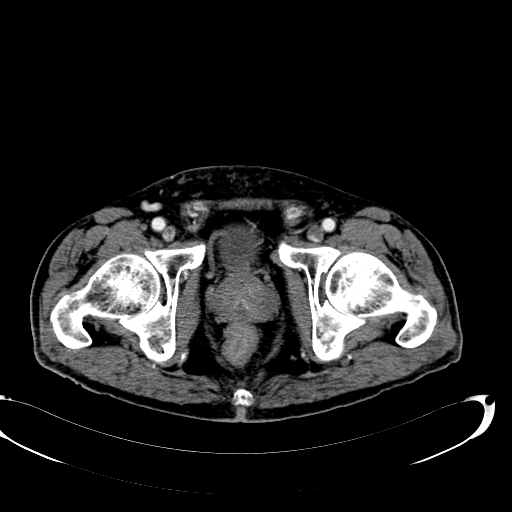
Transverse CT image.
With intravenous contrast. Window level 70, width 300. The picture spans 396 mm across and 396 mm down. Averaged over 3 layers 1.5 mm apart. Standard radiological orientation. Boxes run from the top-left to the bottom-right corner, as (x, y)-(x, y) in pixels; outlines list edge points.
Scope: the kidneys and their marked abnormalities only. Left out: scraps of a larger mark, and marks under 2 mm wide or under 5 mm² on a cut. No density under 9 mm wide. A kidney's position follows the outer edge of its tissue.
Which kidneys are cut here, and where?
No kidney is on this slice, which lies about 17 cm below the level of the kidney.
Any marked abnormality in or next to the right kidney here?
No.
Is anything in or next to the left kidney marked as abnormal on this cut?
No.